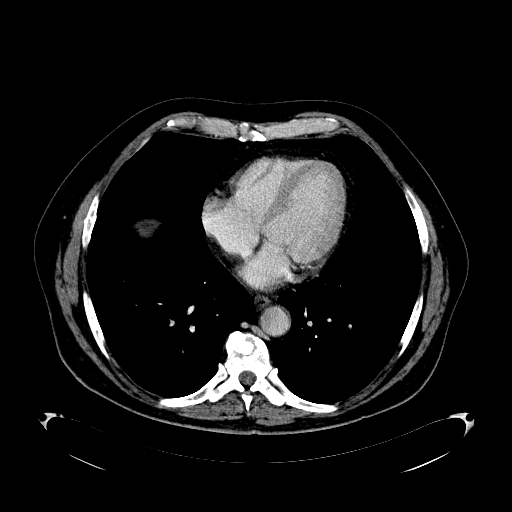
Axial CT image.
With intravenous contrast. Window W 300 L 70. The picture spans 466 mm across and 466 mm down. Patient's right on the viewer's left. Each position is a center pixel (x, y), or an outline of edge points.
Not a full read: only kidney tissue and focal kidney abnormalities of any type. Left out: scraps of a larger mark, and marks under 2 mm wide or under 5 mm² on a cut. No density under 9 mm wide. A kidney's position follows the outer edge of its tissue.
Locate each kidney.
The slice lies above the level of the kidneys, by about 13 cm; no kidney tissue is cut.
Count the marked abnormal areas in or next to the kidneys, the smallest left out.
None.